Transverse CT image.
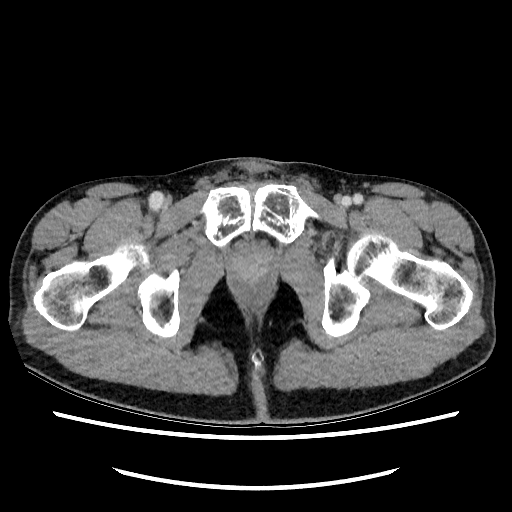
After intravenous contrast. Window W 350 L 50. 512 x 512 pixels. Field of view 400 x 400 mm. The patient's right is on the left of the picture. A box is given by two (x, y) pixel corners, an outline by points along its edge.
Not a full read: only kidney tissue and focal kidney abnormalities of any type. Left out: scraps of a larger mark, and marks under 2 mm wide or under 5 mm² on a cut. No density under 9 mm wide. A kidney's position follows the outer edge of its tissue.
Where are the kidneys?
No kidney is on this slice, which lies about 22 cm below the level of the kidneys.
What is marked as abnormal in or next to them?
None.